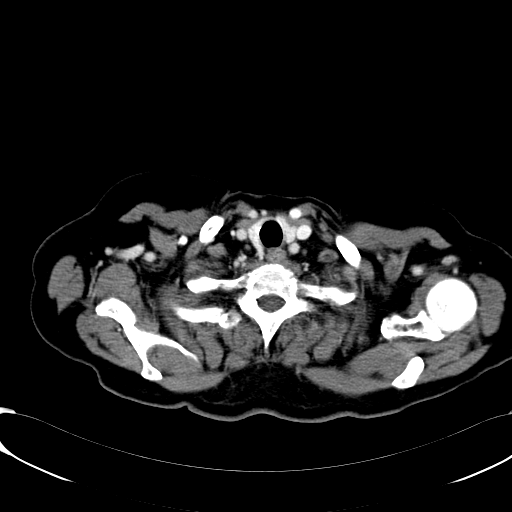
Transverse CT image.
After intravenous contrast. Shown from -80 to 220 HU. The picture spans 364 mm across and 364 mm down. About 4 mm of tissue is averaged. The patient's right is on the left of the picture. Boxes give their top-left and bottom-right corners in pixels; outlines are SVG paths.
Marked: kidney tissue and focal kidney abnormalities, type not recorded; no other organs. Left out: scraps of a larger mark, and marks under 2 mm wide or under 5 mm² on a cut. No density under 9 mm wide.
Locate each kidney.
This slice is roughly 28 cm above the level of the kidneys and shows no kidney.
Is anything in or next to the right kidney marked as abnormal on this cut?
No.
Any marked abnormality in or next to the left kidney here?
No.